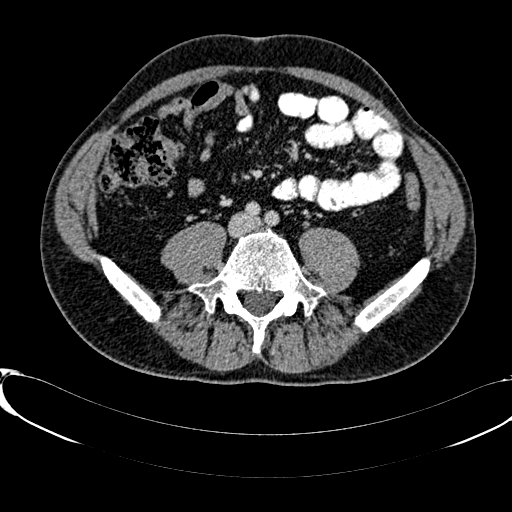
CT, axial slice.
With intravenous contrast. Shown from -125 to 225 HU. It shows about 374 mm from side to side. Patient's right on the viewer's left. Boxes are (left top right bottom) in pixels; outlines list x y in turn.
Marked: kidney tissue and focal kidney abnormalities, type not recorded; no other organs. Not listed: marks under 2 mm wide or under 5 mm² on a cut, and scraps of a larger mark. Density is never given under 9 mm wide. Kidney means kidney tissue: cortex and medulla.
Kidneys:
The slice lies below the level of the kidneys, by about 4 cm; no kidney tissue is cut.